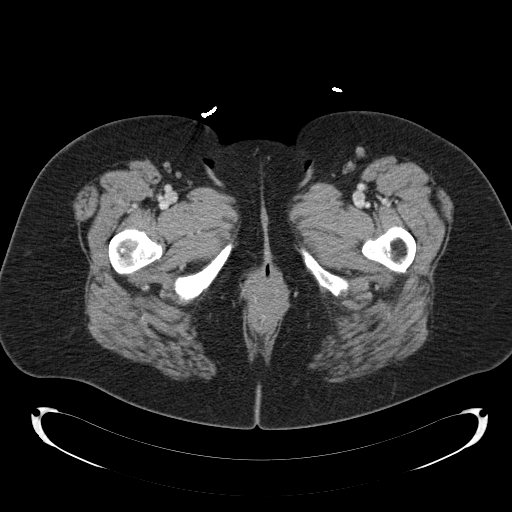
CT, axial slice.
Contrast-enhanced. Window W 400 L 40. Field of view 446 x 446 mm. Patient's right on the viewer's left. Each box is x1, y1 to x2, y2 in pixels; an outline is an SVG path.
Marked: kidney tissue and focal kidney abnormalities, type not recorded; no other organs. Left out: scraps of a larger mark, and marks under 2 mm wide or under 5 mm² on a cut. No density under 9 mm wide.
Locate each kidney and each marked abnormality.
No kidney is on this slice, which lies roughly 21 cm below the level of the kidneys.